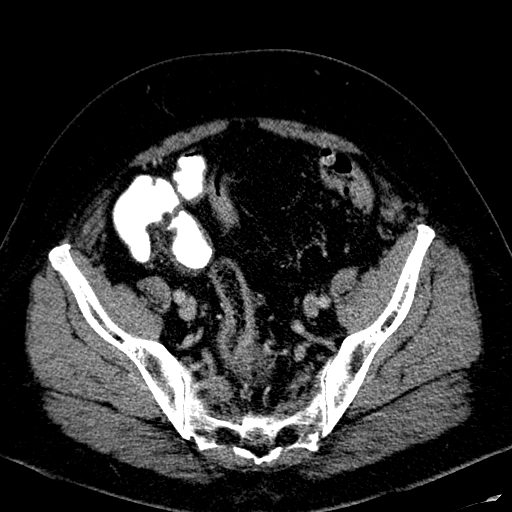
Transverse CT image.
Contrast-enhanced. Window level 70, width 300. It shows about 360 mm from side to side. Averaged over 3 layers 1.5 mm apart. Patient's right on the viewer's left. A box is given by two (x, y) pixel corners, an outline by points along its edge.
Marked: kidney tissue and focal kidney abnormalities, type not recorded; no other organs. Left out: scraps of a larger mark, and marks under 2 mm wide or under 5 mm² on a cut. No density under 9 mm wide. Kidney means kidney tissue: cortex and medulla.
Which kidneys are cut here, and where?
No kidney is on this slice, which lies about 11 cm below the level of the kidneys.
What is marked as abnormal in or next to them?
None.